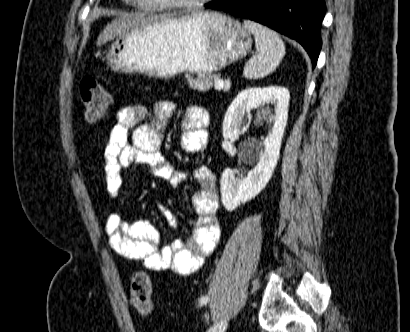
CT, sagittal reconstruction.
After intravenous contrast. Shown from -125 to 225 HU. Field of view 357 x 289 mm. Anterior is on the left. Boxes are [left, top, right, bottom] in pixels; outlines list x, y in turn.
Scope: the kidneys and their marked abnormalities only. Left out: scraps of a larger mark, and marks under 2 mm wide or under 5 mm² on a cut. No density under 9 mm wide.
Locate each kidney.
Left kidney tissue: outline [265, 86, 285, 86, 289, 91, 287, 124, 281, 140, 281, 148, 278, 162, 274, 168, 271, 179, 265, 188, 257, 196, 247, 203, 244, 203, 237, 207, 235, 210, 226, 210, 221, 201, 221, 174, 223, 173, 224, 169, 232, 169, 239, 176, 247, 176, 258, 163, 259, 155, 262, 154, 265, 147, 264, 141, 267, 137, 267, 134, 270, 131, 270, 125, 268, 124, 267, 119, 265, 117, 258, 115, 259, 112, 257, 110, 252, 110, 246, 115, 243, 122, 244, 124, 239, 136, 235, 139, 227, 139, 223, 136, 223, 124, 226, 110, 234, 98, 242, 90, 246, 88, 263, 88].
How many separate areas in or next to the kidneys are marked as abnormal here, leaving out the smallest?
One.
- Marked area at the sinus of the left kidney, at [236, 137, 263, 165]; possibly part of the collecting system rather than a lesion; attenuation near 10 HU, lower than the kidney tissue beside it (about 160 HU).